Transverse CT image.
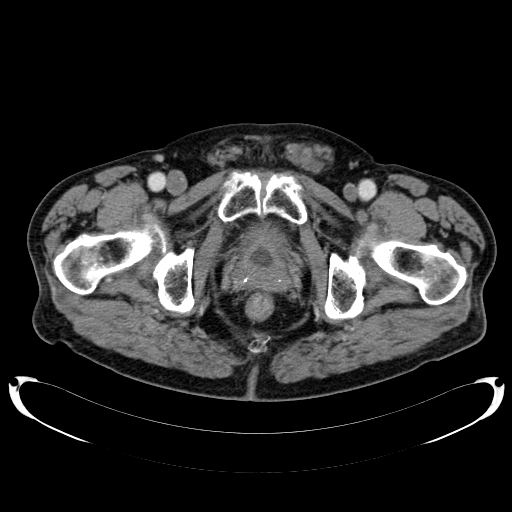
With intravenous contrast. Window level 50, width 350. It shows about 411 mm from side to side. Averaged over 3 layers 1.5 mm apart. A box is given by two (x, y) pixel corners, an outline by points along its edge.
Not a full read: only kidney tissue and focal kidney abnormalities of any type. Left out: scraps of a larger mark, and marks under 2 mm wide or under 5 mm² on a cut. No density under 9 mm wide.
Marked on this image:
This slice is about 17 cm below the level of the kidneys and shows no kidney.